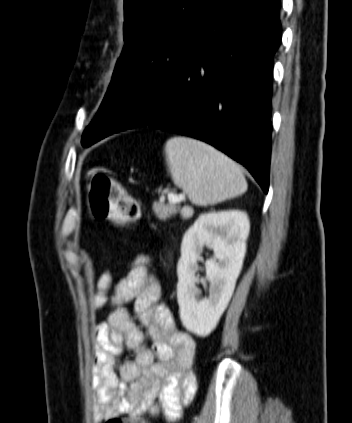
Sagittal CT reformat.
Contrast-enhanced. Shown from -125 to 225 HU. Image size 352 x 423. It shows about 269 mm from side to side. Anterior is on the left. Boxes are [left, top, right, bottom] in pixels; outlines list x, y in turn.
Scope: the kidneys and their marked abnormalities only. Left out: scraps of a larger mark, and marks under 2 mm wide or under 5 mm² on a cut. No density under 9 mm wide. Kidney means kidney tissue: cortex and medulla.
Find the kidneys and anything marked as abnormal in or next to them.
Left kidney tissue: [175, 207, 252, 339].
No focal abnormality is marked in the left kidney on this image.